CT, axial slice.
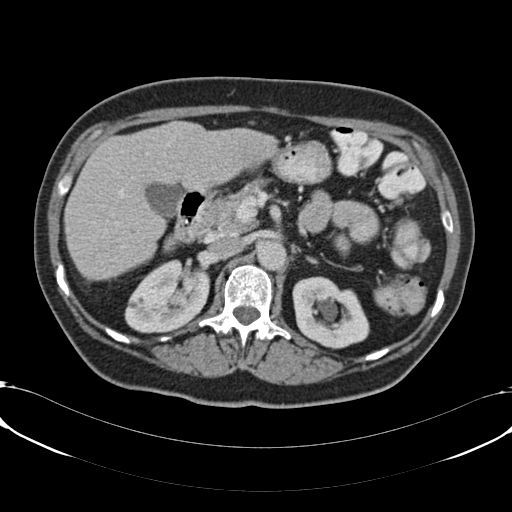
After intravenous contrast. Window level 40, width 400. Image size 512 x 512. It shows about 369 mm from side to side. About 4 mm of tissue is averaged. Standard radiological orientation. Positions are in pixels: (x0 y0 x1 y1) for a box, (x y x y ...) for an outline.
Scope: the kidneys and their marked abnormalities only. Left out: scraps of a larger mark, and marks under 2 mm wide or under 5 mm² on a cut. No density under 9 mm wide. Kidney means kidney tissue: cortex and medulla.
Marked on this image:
The right renal parenchyma is at (123 259 212 336). Left kidney (291 275 371 351).
- Right renal abnormality, at (128 300 138 309); only its edge is cut here.
No abnormality is recorded in the left kidney on this cut.